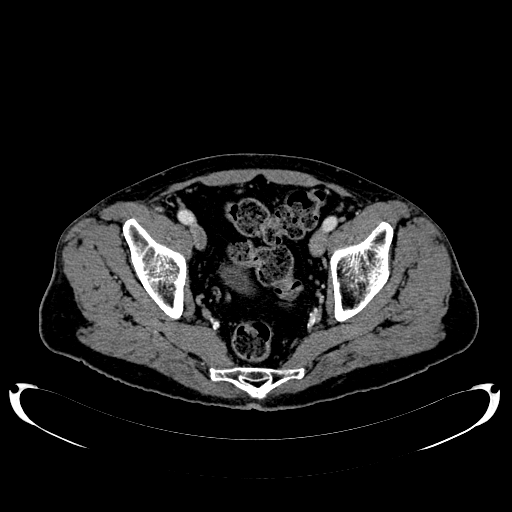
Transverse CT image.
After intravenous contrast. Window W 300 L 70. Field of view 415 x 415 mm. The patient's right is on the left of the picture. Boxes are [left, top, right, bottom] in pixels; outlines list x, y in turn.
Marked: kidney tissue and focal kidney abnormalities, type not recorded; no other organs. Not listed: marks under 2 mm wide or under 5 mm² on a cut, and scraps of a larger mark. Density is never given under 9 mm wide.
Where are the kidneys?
The slice lies below the level of the kidneys, by roughly 14 cm; no kidney tissue is cut.
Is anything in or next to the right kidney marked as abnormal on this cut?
No.
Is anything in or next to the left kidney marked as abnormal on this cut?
No.